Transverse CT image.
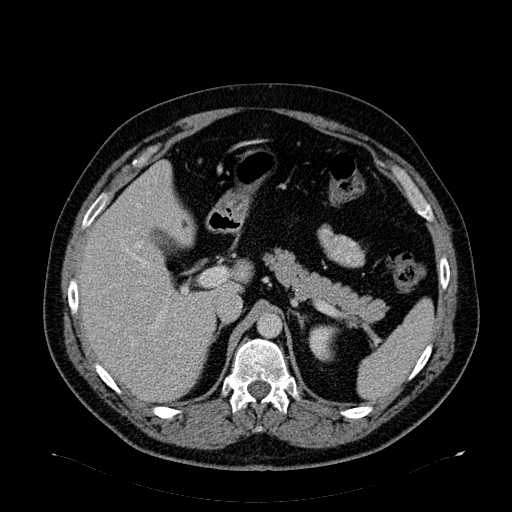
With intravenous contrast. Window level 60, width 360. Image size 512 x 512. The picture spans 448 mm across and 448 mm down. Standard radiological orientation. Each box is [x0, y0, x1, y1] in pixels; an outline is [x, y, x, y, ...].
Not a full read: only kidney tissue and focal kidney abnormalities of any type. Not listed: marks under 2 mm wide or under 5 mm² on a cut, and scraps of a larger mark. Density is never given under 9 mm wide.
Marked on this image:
No right kidney on this image. Left kidney [308, 325, 336, 362]; the slice crosses its upper pole.
No focal abnormality is recorded in the left kidney on this cut.